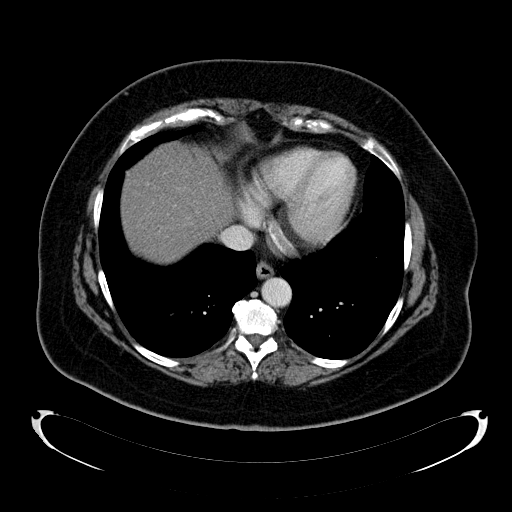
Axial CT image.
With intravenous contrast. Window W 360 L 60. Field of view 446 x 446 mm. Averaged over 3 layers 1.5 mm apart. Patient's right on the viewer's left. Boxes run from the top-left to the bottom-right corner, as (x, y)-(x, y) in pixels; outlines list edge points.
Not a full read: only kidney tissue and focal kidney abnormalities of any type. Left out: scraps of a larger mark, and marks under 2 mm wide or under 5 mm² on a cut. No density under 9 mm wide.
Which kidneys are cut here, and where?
The slice lies above the level of the kidneys, by roughly 8 cm; no kidney tissue is cut.
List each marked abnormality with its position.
None.